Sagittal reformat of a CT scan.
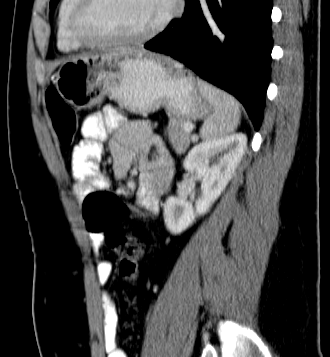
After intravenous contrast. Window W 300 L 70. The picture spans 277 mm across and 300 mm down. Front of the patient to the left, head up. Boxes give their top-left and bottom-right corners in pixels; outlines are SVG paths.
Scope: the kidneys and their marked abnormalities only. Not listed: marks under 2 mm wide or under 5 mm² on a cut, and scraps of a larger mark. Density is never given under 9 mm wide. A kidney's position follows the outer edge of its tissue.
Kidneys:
The left renal parenchyma is at x1=162 y1=131 x2=249 y2=236.
No focal abnormality is marked in the left kidney on this image.